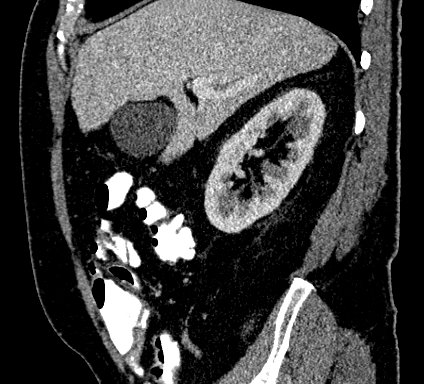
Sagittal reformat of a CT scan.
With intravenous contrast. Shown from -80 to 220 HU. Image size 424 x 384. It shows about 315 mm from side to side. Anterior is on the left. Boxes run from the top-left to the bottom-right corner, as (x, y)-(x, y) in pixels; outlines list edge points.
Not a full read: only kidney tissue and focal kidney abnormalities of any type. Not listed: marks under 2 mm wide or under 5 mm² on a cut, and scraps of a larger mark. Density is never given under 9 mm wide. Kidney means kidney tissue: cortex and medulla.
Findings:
Right kidney tissue: (203, 86)-(327, 237).
The right kidney shows no marked abnormality here.